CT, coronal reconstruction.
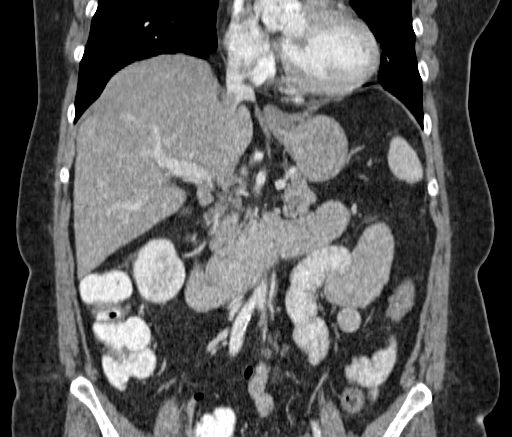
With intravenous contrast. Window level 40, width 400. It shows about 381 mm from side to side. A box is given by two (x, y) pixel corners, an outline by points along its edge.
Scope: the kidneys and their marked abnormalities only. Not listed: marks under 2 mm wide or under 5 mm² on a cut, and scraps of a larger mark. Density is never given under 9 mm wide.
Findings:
Right kidney tissue: outline (155, 240) (167, 240) (171, 242) (173, 247) (175, 248) (177, 255) (183, 263) (185, 270) (184, 282) (177, 294) (168, 302) (165, 302) (163, 304) (156, 304) (154, 302) (148, 302) (145, 300) (138, 288) (137, 281) (134, 276) (134, 265) (142, 248) (146, 246) (149, 242) (153, 242). No left kidney on this image.